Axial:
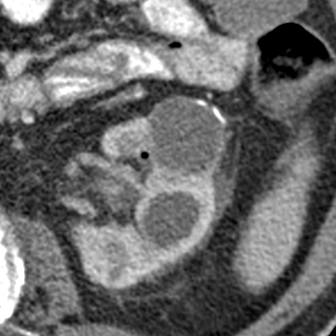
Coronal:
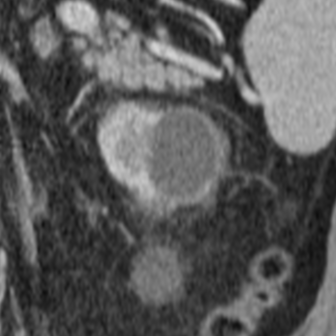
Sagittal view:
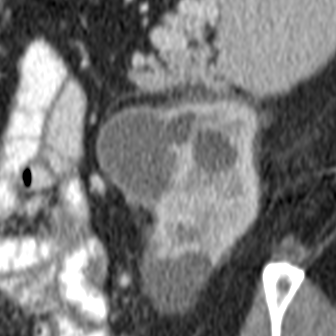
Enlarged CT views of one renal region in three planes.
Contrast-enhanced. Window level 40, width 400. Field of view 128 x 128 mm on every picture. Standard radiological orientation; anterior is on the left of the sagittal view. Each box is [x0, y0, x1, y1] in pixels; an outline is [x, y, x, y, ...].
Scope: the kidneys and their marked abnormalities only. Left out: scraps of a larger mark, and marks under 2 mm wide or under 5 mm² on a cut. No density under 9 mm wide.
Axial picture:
Left kidney tissue: outline [140, 119, 148, 119, 149, 140, 158, 161, 166, 171, 167, 177, 171, 183, 172, 184, 180, 176, 197, 175, 206, 171, 213, 164, 216, 164, 216, 223, 214, 225, 214, 234, 211, 233, 210, 240, 207, 243, 204, 242, 187, 257, 147, 280, 137, 282, 123, 289, 102, 289, 95, 282, 92, 282, 83, 275, 83, 264, 69, 236, 69, 226, 74, 221, 80, 221, 82, 223, 95, 223, 100, 228, 133, 228, 137, 226, 135, 225, 137, 222, 137, 201, 144, 190, 144, 185, 148, 179, 148, 172, 139, 159, 133, 155, 128, 155, 126, 157, 110, 157, 103, 150, 103, 140, 111, 130, 119, 126, 123, 126, 131, 121, 138, 121], at the level of its mid portion.
- The left kidney has a lesion of 7 mm, posteromedial part, at [106, 264, 123, 286].
- The left kidney has a lesion of 23 mm, at [142, 189, 202, 249]; average density 5 HU, close to water in density.
- 34 mm lesion of the left kidney, anterolateral part, at [146, 94, 228, 186]; average density 20 HU, close to water in density.
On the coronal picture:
Left kidney tissue: outline [130, 103, 142, 104, 154, 109, 163, 108, 166, 110, 165, 115, 156, 125, 151, 152, 146, 159, 145, 169, 151, 177, 161, 202, 168, 208, 168, 212, 135, 211, 133, 209, 135, 201, 134, 194, 124, 190, 112, 178, 106, 158, 100, 146, 100, 141, 97, 135, 97, 125, 99, 118, 102, 115, 102, 110].
Lesion of the left kidney, lower pole, 21 mm, at [129, 253, 184, 307].
The left kidney has a lesion of 40 mm, lateral part, at [143, 103, 229, 209].
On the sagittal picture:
Left kidney tissue: outline [210, 102, 239, 104, 250, 109, 257, 117, 256, 134, 259, 146, 257, 151, 257, 162, 260, 171, 260, 181, 262, 184, 262, 190, 259, 194, 261, 210, 253, 225, 245, 233, 233, 250, 228, 255, 221, 257, 225, 260, 216, 273, 213, 272, 207, 258, 204, 255, 183, 254, 161, 259, 150, 257, 148, 262, 142, 263, 145, 248, 152, 229, 152, 221, 148, 210, 171, 189, 173, 184, 173, 173, 176, 168, 176, 160, 173, 146, 186, 139, 191, 134, 191, 126, 195, 119, 192, 113, 183, 113, 165, 121, 160, 115, 160, 110, 165, 108, 179, 108, 183, 105, 197, 105].
- 42 mm lesion of the left kidney, anterior part, outline [140, 106, 150, 106, 159, 109, 160, 114, 165, 118, 166, 121, 182, 113, 193, 113, 195, 116, 191, 128, 191, 136, 174, 146, 173, 149, 175, 152, 177, 167, 173, 175, 172, 189, 154, 207, 131, 207, 126, 201, 124, 195, 106, 176, 96, 151, 96, 142, 102, 125, 111, 117, 122, 112, 123, 110].
- Lesion of the left kidney, lower pole, 28 mm, at [140, 252, 215, 318].
- 10 mm lesion of the left kidney, at [176, 223, 206, 244].
- The left kidney has a lesion of 18 mm, at [190, 127, 238, 177].
Axial [146, 94, 228, 186], coronal [143, 103, 229, 209] and sagittal [94, 104, 197, 209] show the same lesion: left kidney, anterolateral part, at the junction of the lower pole and mid portion, 31 x 38 x 39 mm (transverse x AP x craniocaudal).